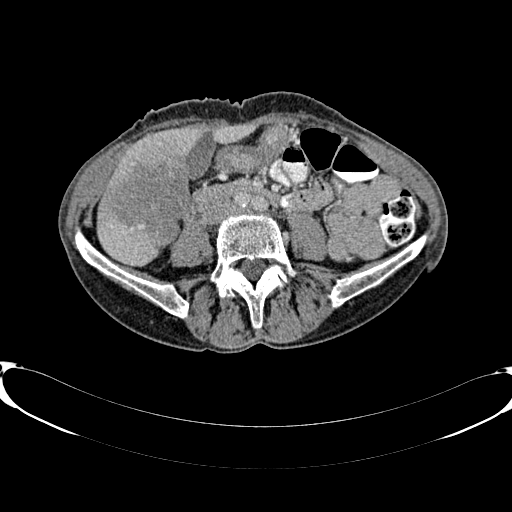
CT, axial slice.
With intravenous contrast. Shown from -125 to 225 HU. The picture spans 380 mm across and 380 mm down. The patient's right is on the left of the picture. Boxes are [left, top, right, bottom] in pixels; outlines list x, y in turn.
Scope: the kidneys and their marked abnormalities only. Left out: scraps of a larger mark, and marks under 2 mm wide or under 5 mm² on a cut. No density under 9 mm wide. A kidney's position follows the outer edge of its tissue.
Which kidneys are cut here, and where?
The slice lies below the level of the kidneys, by less than 3 cm; no kidney tissue is cut.
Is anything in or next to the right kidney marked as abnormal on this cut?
No.
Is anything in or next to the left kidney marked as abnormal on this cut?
No.